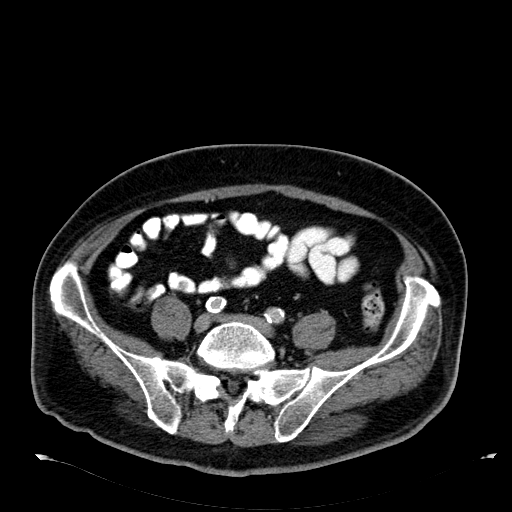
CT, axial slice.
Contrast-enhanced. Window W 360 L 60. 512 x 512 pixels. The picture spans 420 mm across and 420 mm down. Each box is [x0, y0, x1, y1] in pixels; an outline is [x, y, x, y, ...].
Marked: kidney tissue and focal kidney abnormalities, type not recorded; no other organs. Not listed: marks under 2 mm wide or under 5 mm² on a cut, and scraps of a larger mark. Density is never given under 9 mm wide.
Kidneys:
The slice lies below the level of the kidneys, by about 9 cm; no kidney tissue is cut.